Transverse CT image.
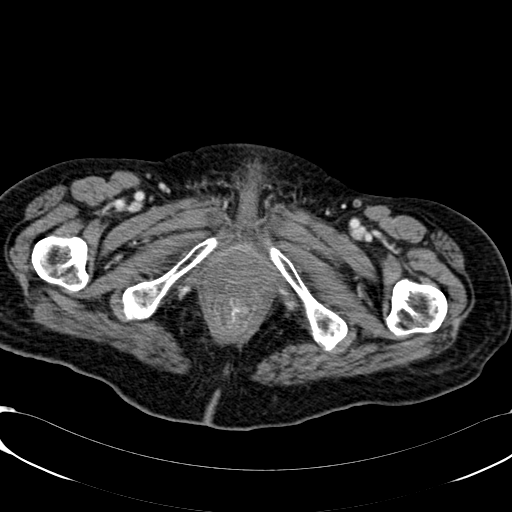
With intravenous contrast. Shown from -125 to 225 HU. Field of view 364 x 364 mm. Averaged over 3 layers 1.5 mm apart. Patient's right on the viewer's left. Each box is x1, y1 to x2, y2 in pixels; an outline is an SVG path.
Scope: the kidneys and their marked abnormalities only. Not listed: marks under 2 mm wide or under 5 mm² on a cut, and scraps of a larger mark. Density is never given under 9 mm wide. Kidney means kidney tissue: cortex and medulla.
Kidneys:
No kidney is on this slice, which lies about 20 cm below the level of the kidneys.